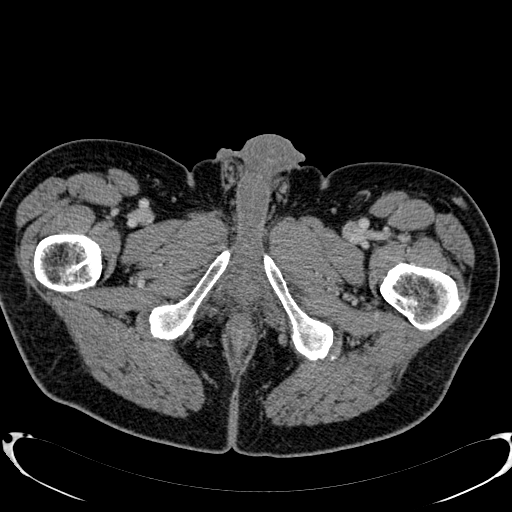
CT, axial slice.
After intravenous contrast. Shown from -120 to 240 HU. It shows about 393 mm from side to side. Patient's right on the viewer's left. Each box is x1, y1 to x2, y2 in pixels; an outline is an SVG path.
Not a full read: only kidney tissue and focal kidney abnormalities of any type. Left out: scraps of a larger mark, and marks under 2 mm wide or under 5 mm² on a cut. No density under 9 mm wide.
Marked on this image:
The slice lies below the level of the kidneys, by roughly 22 cm; no kidney tissue is cut.